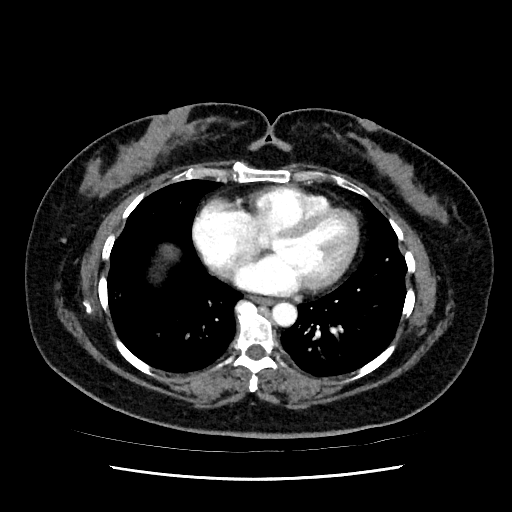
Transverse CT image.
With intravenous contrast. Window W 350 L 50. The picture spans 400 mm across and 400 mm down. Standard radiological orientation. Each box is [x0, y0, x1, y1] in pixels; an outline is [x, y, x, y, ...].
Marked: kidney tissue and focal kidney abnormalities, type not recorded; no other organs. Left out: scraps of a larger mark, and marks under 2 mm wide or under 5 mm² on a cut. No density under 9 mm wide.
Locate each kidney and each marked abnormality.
This slice is about 9 cm above the level of the kidneys and shows no kidney.